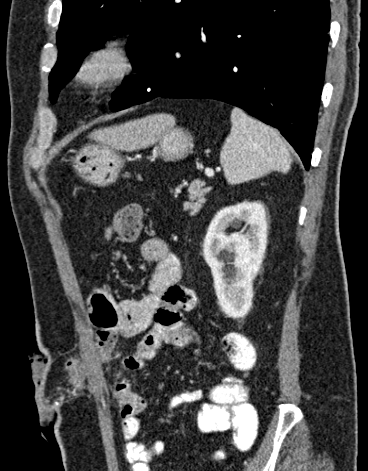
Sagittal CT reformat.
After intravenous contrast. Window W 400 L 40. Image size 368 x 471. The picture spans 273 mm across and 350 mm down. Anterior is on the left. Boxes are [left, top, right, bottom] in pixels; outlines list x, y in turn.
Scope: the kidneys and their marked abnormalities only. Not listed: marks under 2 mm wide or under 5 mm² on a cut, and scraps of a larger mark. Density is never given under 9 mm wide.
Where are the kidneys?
The left renal parenchyma is at [200, 200, 270, 321].
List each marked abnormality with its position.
The left kidney shows no marked focal lesion here.